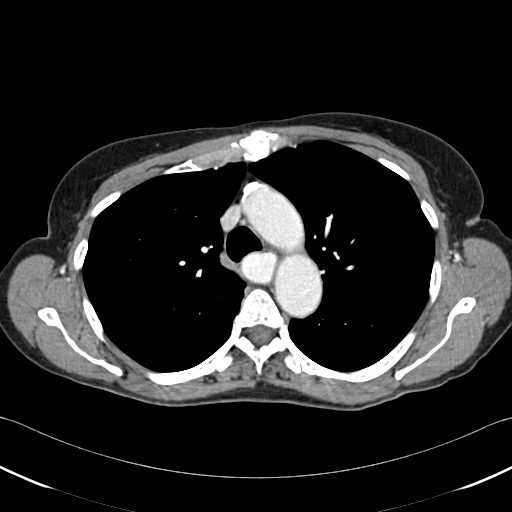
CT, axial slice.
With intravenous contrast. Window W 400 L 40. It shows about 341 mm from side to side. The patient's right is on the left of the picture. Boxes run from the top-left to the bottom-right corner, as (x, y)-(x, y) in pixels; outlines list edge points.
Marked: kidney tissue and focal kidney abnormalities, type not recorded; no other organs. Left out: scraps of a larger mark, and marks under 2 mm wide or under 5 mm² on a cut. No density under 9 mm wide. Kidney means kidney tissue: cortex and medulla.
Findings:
No kidney is on this slice, which lies about 15 cm above the level of the kidneys.